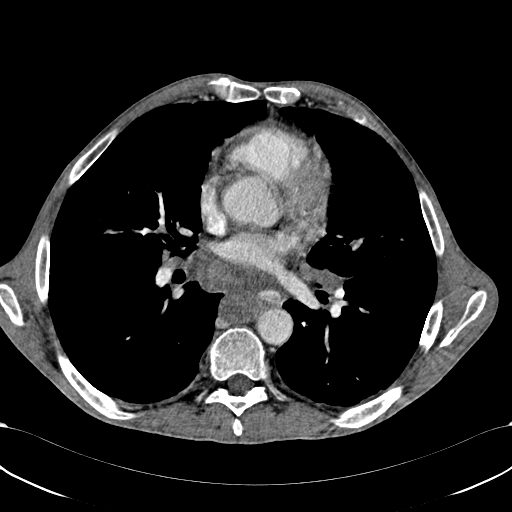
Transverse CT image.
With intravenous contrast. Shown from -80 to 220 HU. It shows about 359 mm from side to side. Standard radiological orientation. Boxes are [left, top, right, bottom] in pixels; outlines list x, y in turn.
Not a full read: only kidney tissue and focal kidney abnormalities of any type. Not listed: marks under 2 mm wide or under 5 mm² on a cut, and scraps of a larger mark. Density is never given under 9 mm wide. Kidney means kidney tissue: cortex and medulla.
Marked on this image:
No kidney is on this slice, which lies roughly 16 cm above the level of the kidney.